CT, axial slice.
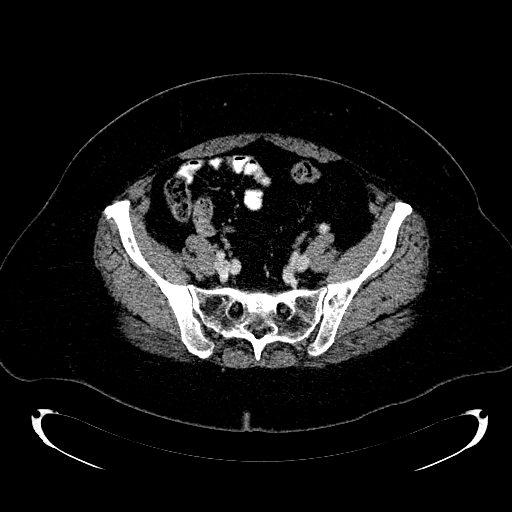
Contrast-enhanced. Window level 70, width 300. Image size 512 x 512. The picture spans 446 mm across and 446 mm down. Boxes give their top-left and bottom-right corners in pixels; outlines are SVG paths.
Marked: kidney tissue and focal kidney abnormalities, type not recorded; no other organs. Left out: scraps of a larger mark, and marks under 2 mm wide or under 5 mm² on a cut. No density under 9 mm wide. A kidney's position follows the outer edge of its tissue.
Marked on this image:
No kidney is on this slice, which lies about 7 cm below the level of the kidneys.